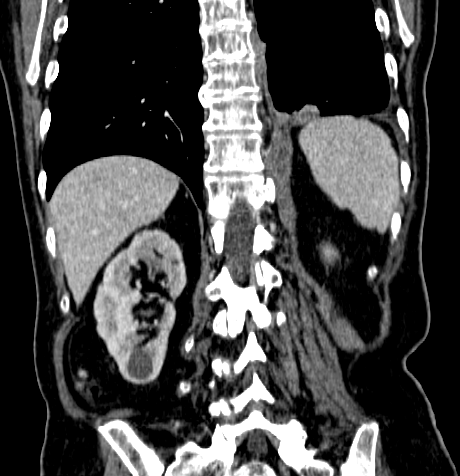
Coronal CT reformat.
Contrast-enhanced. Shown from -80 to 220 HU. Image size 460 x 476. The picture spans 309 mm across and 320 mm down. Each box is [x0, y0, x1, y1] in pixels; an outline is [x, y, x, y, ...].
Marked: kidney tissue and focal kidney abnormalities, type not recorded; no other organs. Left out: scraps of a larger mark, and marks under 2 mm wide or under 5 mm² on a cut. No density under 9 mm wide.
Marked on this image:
Right kidney tissue: outline [146, 230, 162, 230, 176, 241, 182, 252, 182, 258, 184, 261, 187, 281, 181, 294, 177, 299, 174, 299, 171, 297, 172, 288, 168, 285, 166, 281, 166, 274, 161, 270, 160, 266, 148, 266, 143, 261, 140, 261, 137, 266, 132, 267, 130, 286, 137, 295, 139, 301, 133, 312, 136, 324, 136, 352, 130, 359, 130, 364, 127, 369, 132, 373, 134, 377, 142, 380, 148, 376, 151, 371, 152, 365, 148, 354, 143, 350, 145, 345, 151, 341, 155, 335, 159, 333, 161, 322, 167, 306, 172, 306, 176, 313, 174, 324, 167, 340, 166, 357, 163, 361, 160, 372, 156, 377, 146, 384, 134, 384, 120, 374, 120, 370, 104, 341, 98, 333, 97, 320, 94, 313, 94, 302, 98, 288, 104, 284, 103, 277, 108, 264, 131, 244, 138, 232, 144, 232]. Left kidney tissue: [318, 241, 342, 261].
Abnormality of the right kidney, at [99, 281, 105, 287]; smaller than 5 mm in this plane. 21 mm abnormality of the right kidney, lower third, at [126, 347, 153, 381]; average density 20 HU, darker than the nearby kidney tissue (about 115 HU). Right renal abnormality, at [171, 258, 180, 267]; under 5 mm on this cut.
The left kidney shows no marked abnormality here.